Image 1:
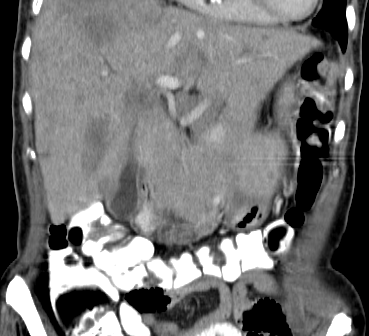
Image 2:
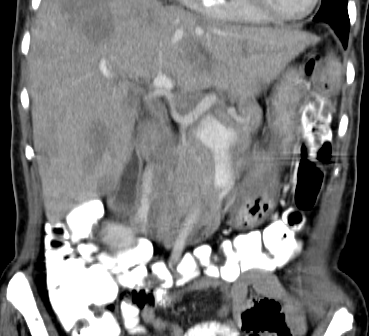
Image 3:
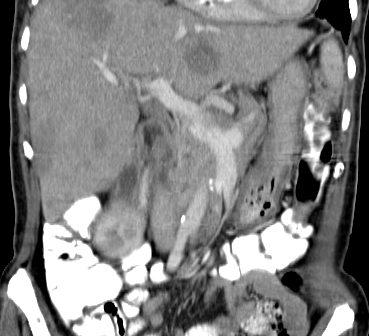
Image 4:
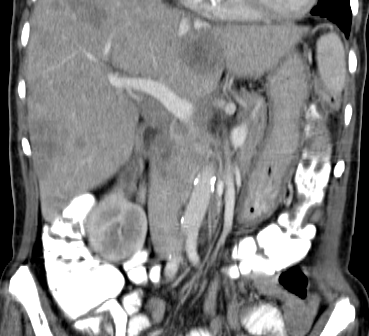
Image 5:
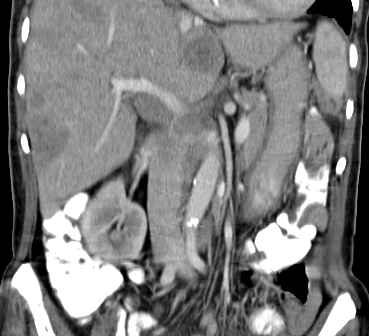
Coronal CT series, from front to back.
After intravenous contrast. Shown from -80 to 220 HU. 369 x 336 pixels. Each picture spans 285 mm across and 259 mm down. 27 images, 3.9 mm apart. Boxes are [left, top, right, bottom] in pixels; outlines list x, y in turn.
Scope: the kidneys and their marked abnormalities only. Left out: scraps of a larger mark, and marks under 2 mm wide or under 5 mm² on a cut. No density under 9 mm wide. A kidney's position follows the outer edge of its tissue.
Right kidney: first seen on image 2. Image 4: right kidney [86, 190, 149, 262]. Images 1 to 5: no focal lesion recorded.
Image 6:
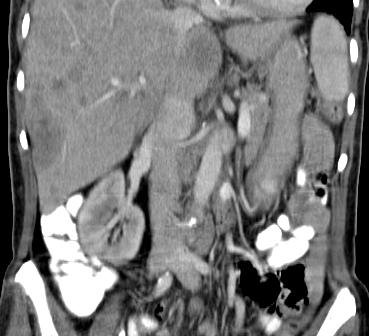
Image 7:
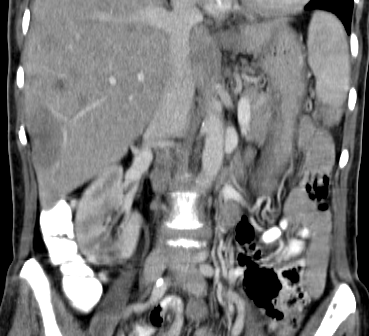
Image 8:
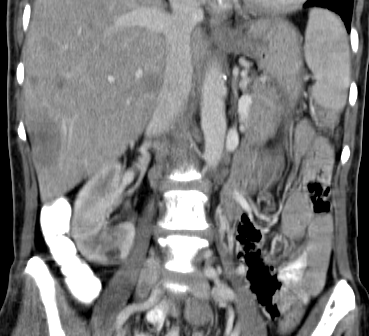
On image 7, right kidney [74, 163, 142, 267]. The right kidney shows a focal lesion that goes on past image 8.
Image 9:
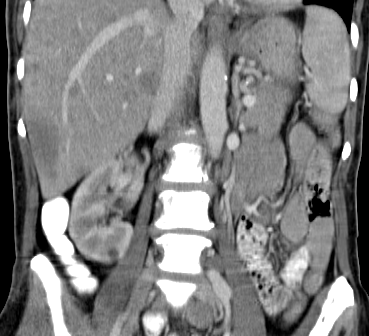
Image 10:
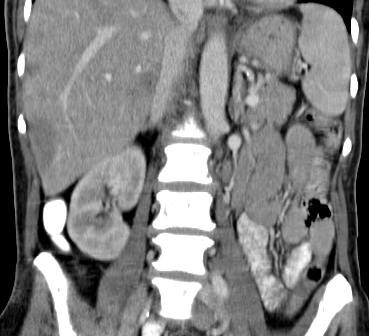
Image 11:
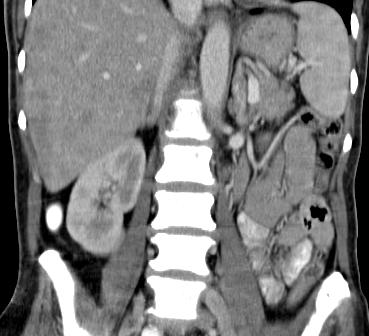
On image 10, right kidney [67, 147, 147, 262]. The right kidney has a focal lesion of 1.1 x 0.9 cm, lower pole, on images 7 to 9, widest on image 8 at [106, 248, 121, 262]; average density 15 HU, close to water in density, hypodense to the adjacent parenchyma (80 HU).
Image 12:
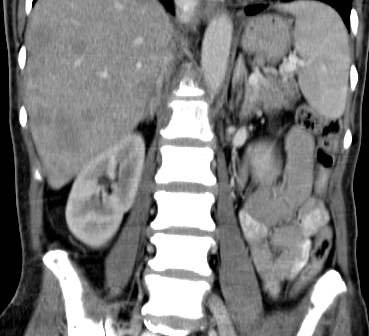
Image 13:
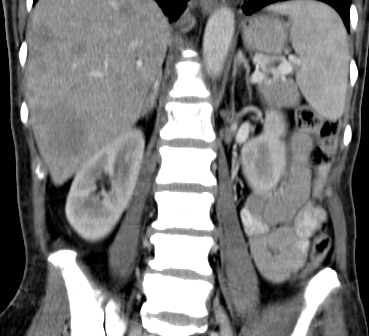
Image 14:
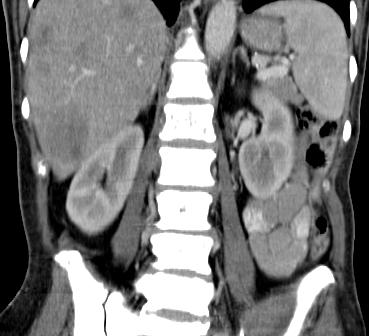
The left kidney comes into view on image 12. Image 14: right kidney [65, 123, 145, 235] and left kidney [238, 89, 298, 202]. No focal lesion is marked on images 12 to 14.
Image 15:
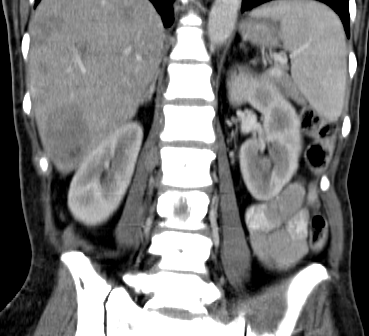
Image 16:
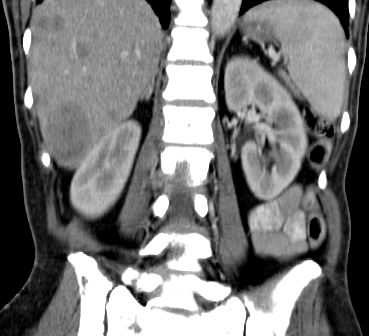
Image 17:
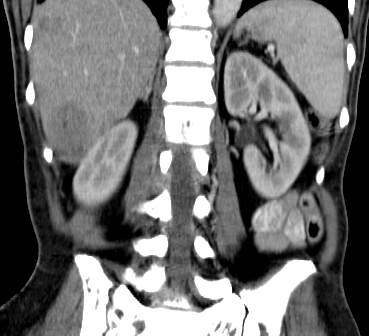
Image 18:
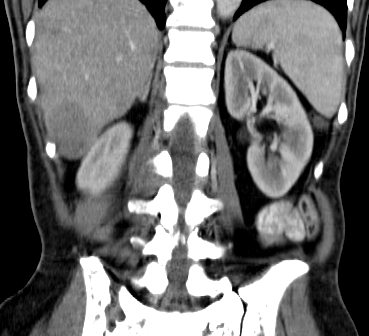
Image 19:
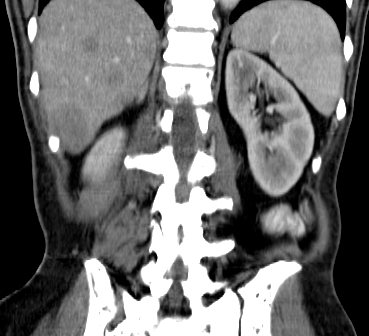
Image 17: right kidney [71, 117, 139, 204] and left kidney [223, 51, 312, 200]. No focal lesion is marked on images 15 to 19. Right kidney: last seen on image 19.
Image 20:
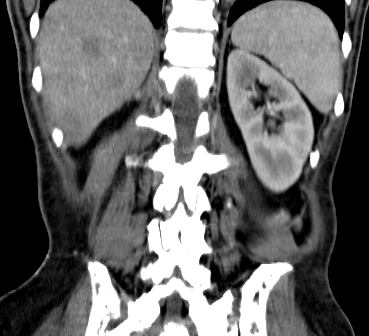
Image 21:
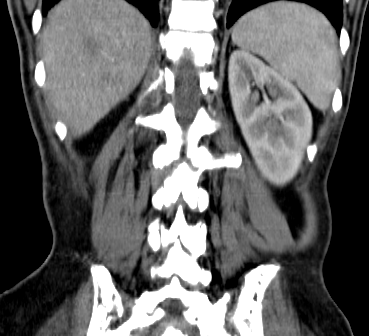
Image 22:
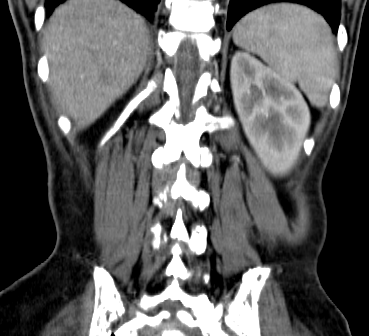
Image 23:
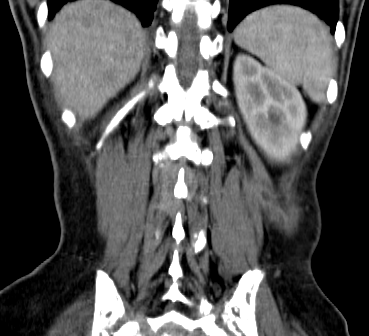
On image 21, left kidney [226, 47, 314, 185]. The left kidney shows a focal lesion that goes on past image 23.
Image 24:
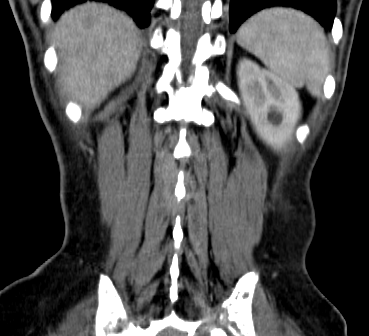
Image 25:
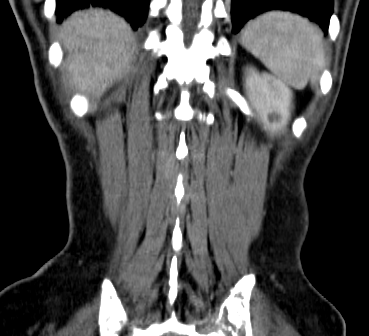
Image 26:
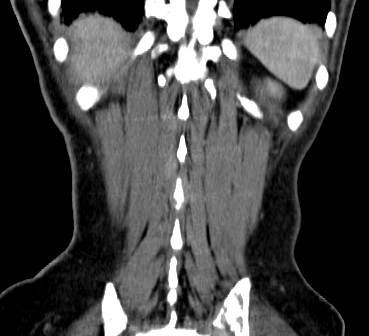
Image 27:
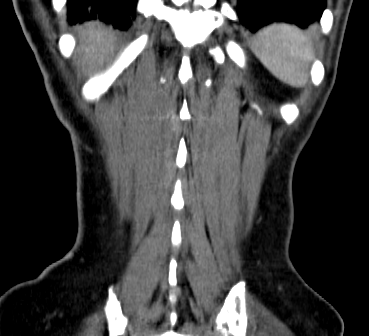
On image 24, left kidney [236, 58, 302, 148]. Focal lesion of the left kidney, posterior interpolar region, 1.4 x 1.2 cm, seen from image 23 to 25; on image 24 it is at [266, 108, 284, 127]; average density 10 HU, near water density. Left kidney: last seen on image 26.
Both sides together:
Right kidney: about 12 cm long, about 150 mL of kidney tissue, one marked focal lesion seen on these images.
The left kidney measures about 12 cm from pole to pole (tissue volume about 150 mL), with one marked focal lesion.